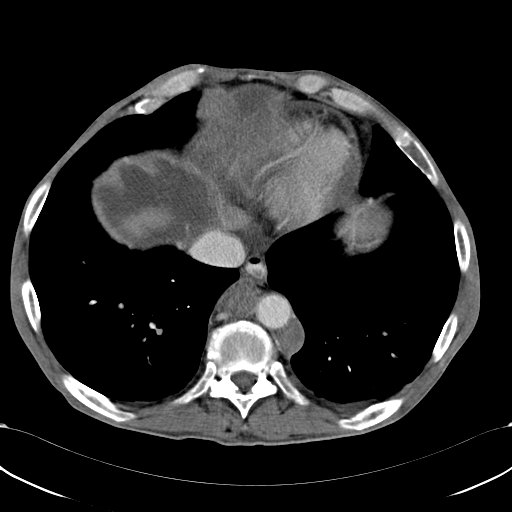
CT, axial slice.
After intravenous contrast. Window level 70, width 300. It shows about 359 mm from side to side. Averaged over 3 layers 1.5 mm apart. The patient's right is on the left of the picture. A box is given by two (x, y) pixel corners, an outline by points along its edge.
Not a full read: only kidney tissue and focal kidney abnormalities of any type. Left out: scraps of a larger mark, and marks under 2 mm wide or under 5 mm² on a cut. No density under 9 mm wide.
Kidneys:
No kidney is on this slice, which lies about 10 cm above the level of the kidney.